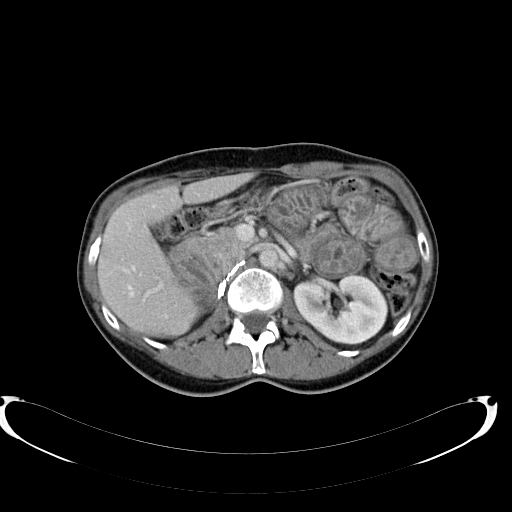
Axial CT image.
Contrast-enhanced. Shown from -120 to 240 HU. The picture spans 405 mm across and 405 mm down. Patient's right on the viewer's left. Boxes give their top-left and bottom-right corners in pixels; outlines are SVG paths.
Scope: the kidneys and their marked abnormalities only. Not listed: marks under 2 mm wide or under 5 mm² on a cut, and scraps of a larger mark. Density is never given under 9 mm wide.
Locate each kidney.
There is no right kidney. Left kidney tissue: outline M352 276H359L370 280L380 290L386 302V314L382 327L374 335L363 342L348 344L338 342L326 337L318 329H316L305 320L302 317L296 305L295 290L298 285L305 282L316 284L322 289L324 304L330 305L331 313L337 317L342 312H352L353 303L356 299V297L353 295H347L343 293L340 289V281L342 279H346Z, at the level of its interpolar region.
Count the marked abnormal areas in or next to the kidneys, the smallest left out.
None to list on this cut.